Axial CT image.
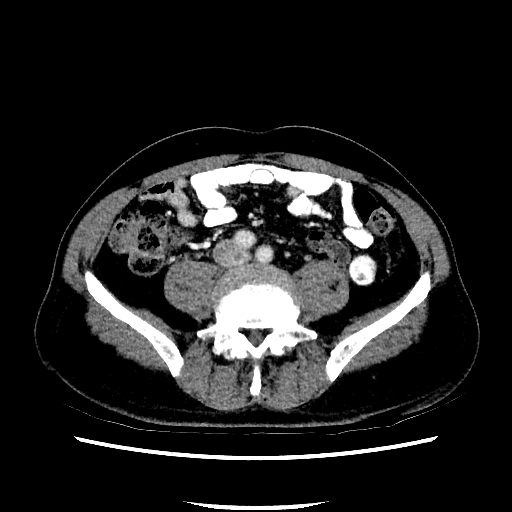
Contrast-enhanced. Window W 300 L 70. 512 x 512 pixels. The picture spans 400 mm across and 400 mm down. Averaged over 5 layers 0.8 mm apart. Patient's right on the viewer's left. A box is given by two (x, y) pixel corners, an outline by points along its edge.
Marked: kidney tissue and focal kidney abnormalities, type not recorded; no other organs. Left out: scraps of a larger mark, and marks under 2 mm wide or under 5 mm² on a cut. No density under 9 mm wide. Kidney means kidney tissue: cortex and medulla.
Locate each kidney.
The slice lies below the level of the kidneys, by roughly 6 cm; no kidney tissue is cut.
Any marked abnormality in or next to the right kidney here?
No.
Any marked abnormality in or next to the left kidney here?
No.